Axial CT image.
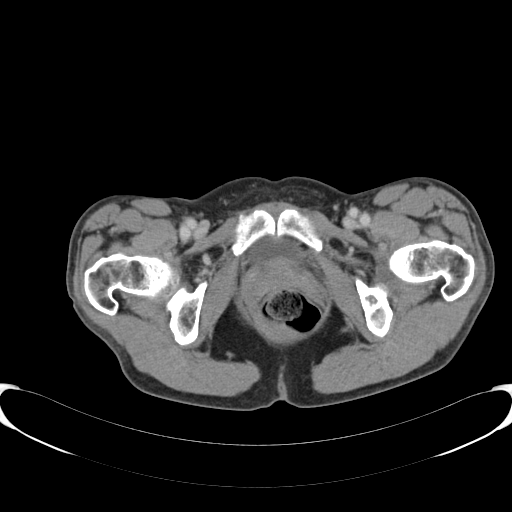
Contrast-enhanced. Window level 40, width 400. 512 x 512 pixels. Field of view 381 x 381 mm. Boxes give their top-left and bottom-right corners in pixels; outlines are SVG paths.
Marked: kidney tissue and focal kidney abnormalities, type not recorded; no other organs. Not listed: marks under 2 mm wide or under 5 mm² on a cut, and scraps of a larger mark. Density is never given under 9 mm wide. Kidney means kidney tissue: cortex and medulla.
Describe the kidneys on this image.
The slice lies below the level of the kidneys, by roughly 15 cm; no kidney tissue is cut.